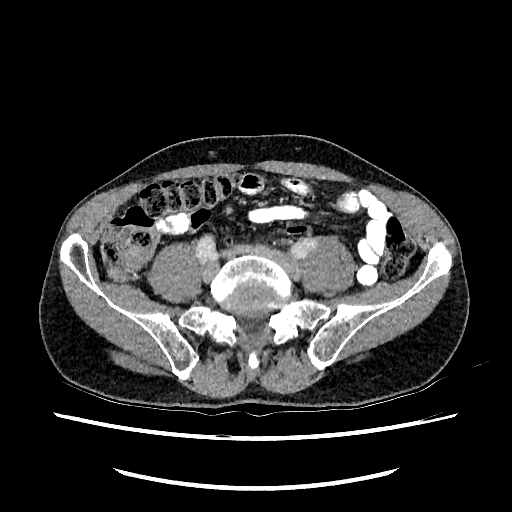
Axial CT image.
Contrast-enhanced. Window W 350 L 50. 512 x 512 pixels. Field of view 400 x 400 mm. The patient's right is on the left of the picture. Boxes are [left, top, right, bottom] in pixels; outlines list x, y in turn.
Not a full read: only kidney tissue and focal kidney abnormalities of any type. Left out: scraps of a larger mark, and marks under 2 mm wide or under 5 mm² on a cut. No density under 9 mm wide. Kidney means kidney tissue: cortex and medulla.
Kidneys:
This slice is roughly 7 cm below the level of the kidneys and shows no kidney.